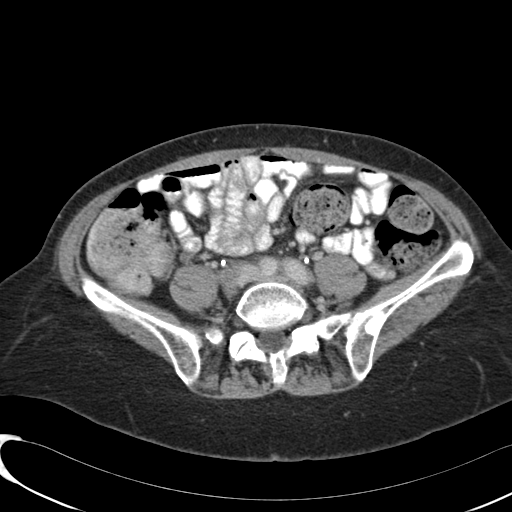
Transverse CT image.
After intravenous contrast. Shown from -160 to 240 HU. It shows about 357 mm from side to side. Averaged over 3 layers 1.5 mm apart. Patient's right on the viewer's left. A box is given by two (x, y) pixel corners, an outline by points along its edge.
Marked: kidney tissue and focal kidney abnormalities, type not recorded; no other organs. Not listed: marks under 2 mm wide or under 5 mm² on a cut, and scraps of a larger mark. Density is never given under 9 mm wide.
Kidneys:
This slice is roughly 5 cm below the level of the kidneys and shows no kidney.